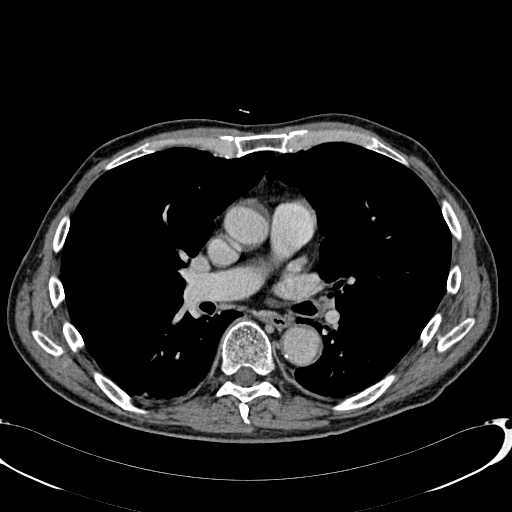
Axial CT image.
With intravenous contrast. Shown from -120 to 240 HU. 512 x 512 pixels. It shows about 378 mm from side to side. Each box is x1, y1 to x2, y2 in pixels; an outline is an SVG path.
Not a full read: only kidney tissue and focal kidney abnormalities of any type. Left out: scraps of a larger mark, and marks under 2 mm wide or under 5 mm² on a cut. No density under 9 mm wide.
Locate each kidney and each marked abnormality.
No kidney is on this slice, which lies roughly 16 cm above the level of the kidneys.